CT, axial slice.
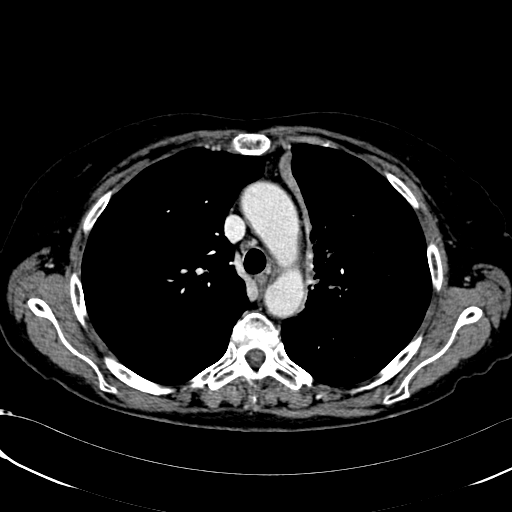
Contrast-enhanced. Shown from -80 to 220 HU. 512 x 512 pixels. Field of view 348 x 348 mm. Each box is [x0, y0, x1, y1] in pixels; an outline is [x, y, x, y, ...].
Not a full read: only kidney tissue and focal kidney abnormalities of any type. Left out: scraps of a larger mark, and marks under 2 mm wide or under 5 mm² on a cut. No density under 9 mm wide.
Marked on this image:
This slice is about 19 cm above the level of the kidneys and shows no kidney.